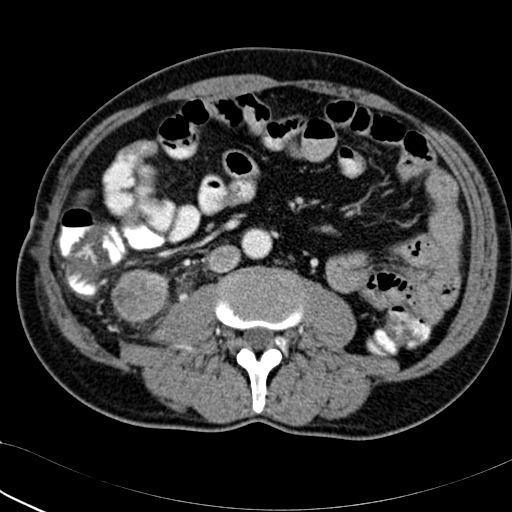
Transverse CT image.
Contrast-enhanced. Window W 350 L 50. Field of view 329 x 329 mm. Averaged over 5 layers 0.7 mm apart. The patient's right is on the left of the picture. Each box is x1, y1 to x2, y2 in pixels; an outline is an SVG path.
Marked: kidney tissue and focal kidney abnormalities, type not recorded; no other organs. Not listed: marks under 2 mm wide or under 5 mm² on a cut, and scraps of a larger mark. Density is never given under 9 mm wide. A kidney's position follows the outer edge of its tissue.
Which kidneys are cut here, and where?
No right kidney tissue is outlined on this cut, only the lesion. The left kidney is not seen on this cut.
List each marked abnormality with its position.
- 3.7 x 3.2 cm lesion of the right kidney, at x1=111 y1=270 x2=169 y2=322; about 65 HU inside.